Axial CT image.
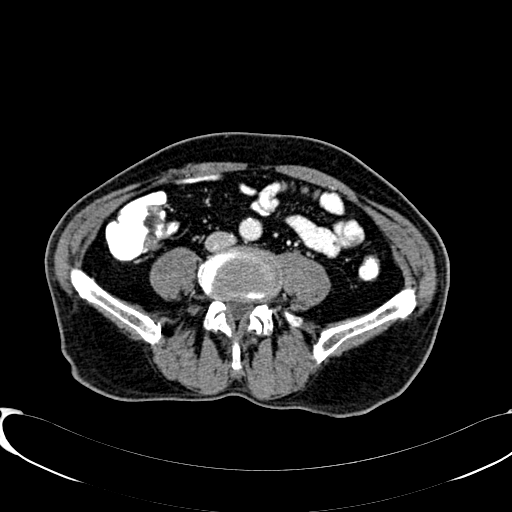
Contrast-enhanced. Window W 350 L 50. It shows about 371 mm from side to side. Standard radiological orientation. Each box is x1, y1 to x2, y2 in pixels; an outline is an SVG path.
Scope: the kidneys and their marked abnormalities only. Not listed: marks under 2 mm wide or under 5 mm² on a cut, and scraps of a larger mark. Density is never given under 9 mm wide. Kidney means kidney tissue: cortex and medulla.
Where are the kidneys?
No kidney is on this slice, which lies about 5 cm below the level of the kidneys.
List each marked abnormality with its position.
None.